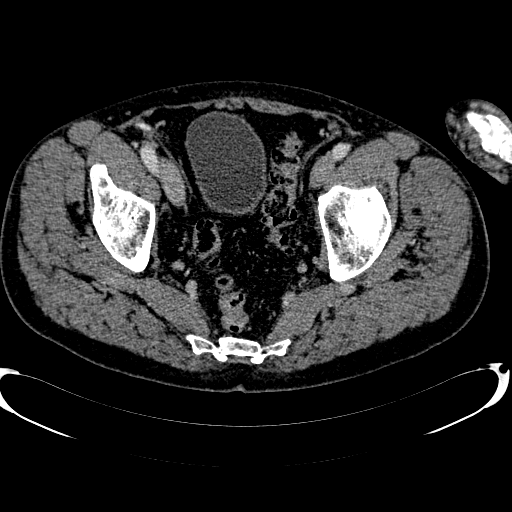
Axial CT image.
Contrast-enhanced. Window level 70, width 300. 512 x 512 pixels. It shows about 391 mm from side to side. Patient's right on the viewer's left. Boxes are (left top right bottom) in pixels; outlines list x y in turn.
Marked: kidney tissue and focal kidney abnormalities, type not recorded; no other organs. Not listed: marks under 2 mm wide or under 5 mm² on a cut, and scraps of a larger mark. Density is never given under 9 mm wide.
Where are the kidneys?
No kidney is on this slice, which lies roughly 13 cm below the level of the kidneys.
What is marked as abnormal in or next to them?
None.